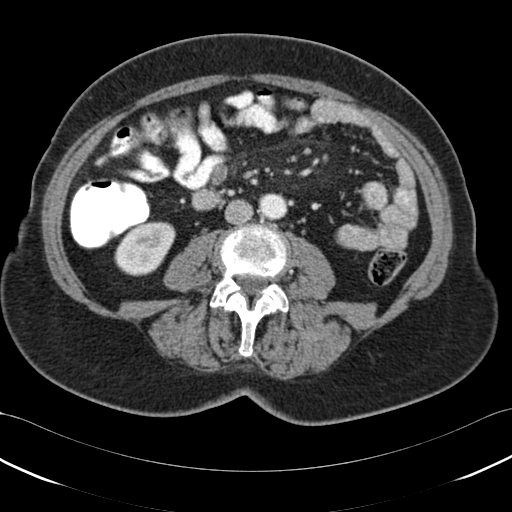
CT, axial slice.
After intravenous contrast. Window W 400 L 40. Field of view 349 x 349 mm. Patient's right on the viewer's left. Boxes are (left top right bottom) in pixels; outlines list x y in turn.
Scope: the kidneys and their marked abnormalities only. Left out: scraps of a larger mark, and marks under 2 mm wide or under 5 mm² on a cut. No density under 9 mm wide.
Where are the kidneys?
Right kidney tissue: (114 220 177 278), cut through its lower pole. No left kidney on this image.
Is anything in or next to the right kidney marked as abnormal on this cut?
No. The right kidney shows no marked focal abnormality here.
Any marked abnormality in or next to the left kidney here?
No.